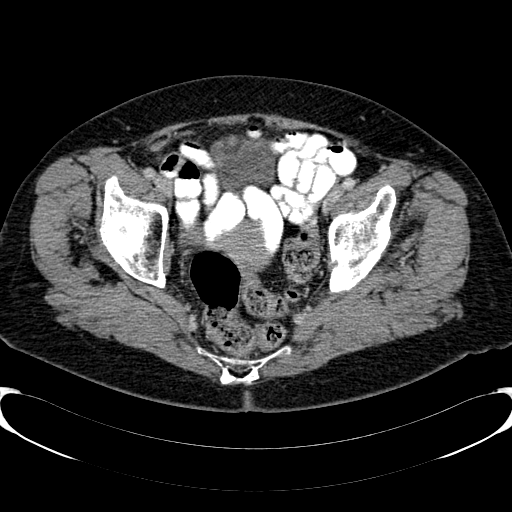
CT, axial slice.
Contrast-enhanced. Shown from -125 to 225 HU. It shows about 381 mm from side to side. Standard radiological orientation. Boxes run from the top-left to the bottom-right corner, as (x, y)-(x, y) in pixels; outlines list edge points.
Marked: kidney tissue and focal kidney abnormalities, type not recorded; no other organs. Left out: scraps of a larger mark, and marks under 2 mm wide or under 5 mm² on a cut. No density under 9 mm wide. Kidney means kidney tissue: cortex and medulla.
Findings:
This slice is roughly 11 cm below the level of the kidneys and shows no kidney.